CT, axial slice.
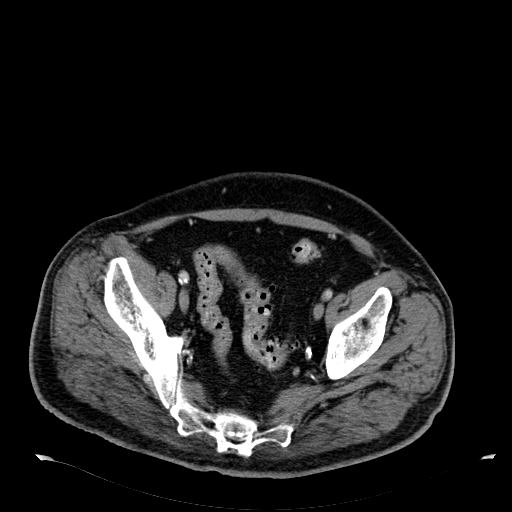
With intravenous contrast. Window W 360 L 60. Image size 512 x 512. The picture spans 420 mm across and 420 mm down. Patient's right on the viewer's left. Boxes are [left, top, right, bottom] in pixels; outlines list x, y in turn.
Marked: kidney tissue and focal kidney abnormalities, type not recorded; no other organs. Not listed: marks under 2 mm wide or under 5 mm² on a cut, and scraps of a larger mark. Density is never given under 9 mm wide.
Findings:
This slice is about 14 cm below the level of the kidneys and shows no kidney.